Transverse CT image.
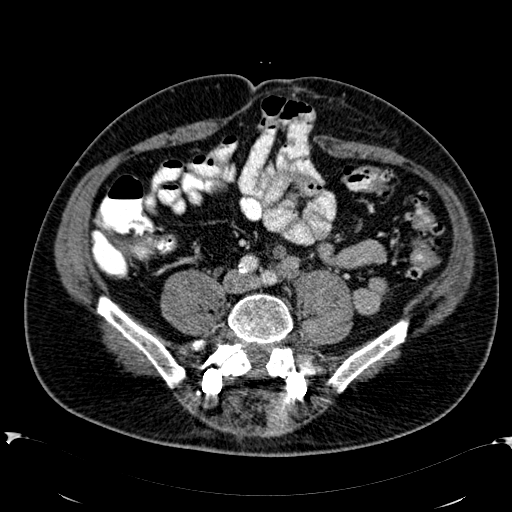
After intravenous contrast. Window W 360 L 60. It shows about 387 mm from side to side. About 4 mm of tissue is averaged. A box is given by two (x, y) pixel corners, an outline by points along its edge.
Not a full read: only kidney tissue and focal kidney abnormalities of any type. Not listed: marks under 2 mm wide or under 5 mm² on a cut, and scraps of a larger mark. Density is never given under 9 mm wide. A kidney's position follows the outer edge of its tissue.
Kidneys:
This slice is roughly 5 cm below the level of the kidneys and shows no kidney.